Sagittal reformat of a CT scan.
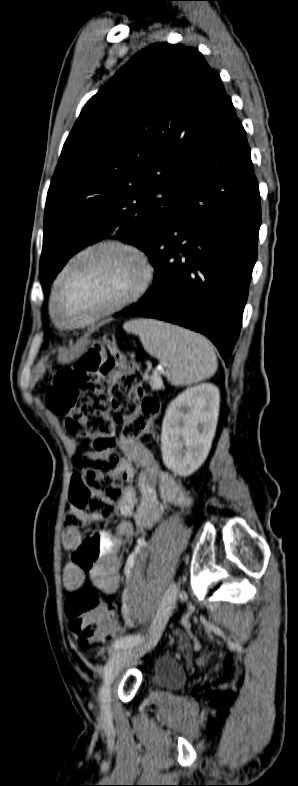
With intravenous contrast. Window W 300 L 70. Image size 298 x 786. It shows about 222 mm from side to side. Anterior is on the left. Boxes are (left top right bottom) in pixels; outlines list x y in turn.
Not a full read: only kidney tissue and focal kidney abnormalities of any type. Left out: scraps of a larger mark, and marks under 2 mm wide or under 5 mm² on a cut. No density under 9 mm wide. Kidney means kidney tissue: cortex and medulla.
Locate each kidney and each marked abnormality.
Left kidney tissue: outline (197 383 214 383 218 387 220 393 220 411 217 418 215 437 209 455 203 464 188 478 181 478 175 472 172 472 165 467 165 463 161 455 161 433 163 428 163 419 171 401 177 397 182 391 188 387 196 385).
No focal abnormality is marked in the left kidney on this image.